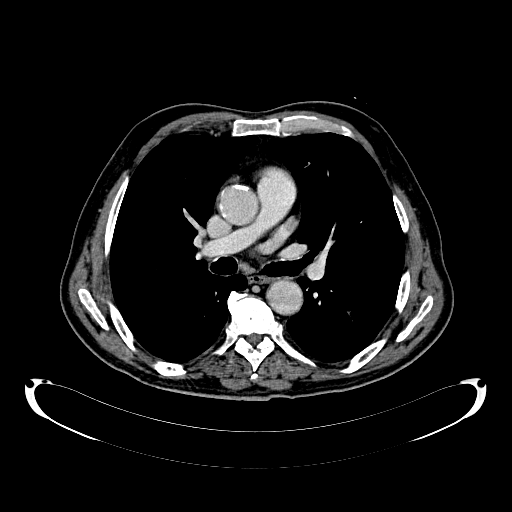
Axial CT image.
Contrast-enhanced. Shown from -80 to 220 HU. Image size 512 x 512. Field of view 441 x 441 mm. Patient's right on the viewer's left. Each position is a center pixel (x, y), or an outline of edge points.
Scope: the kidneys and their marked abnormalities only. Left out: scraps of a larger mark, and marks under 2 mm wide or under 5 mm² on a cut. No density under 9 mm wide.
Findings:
The slice lies above the level of the kidneys, by roughly 14 cm; no kidney tissue is cut.